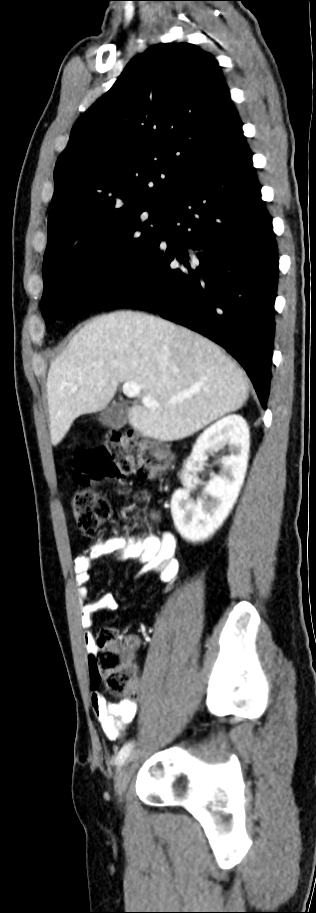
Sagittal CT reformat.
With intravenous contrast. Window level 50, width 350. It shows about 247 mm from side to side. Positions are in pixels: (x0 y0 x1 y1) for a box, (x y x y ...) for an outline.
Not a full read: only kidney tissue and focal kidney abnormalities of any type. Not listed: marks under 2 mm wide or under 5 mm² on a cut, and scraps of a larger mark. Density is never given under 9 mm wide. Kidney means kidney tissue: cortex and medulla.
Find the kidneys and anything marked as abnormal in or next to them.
Right kidney tissue: outline (231 414 238 414 243 417 246 420 251 431 249 461 246 464 247 471 241 486 241 491 223 524 204 540 199 542 192 542 185 539 179 533 172 520 171 498 178 489 183 489 195 501 196 501 200 497 202 489 210 482 210 474 212 472 216 473 220 470 222 463 220 458 225 455 228 455 231 452 230 452 217 452 210 454 208 456 207 461 201 462 192 471 186 471 185 464 186 460 193 451 193 448 200 434 220 419).
No abnormality is recorded in the right kidney on this cut.